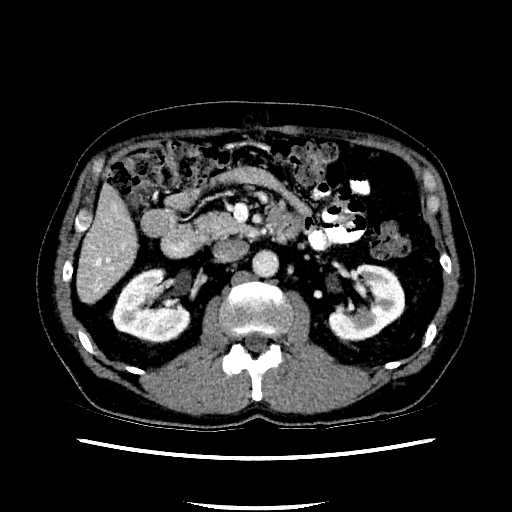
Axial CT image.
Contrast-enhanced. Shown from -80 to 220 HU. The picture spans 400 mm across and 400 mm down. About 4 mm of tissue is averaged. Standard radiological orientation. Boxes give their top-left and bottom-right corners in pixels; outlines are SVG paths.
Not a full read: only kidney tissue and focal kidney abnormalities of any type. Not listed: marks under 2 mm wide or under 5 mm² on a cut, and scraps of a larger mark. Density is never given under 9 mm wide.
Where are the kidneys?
Right kidney tissue: outline M148 270H164V278L160 283L156 285L154 291L146 295L145 301L141 306L142 309L155 311L186 310L189 316L186 329H184L183 332L179 334L177 337L166 340L165 342H152L151 340L140 339L132 334L120 332L116 328L113 320L115 306L118 302L120 293L133 278Z, cut through its interpolar region. Left kidney tissue: outline M360 265L381 266L382 268L392 271L397 276L398 281L401 284L405 296V304L402 314L392 323L385 326L378 334L365 339L348 340L338 337L333 332V330L330 328L329 317L333 312L338 309H344V311L350 315H355L361 308H369L371 302L374 301V297L372 296L370 288L367 287L362 277L357 274V268Z, at the level of its interpolar region.
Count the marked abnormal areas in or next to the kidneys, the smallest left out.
None.
No focal abnormality is recorded in either kidney on this cut.